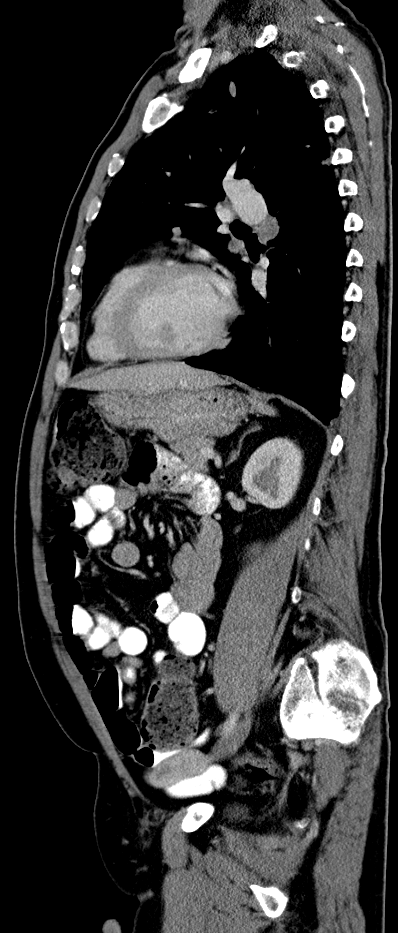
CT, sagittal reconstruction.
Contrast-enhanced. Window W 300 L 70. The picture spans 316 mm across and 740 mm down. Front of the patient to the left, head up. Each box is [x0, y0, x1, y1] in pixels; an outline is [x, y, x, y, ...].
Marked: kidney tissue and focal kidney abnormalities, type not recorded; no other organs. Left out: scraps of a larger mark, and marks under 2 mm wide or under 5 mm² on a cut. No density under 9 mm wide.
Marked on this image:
Left kidney tissue: [239, 435, 304, 511].
No lesion is recorded in the left kidney on this cut.